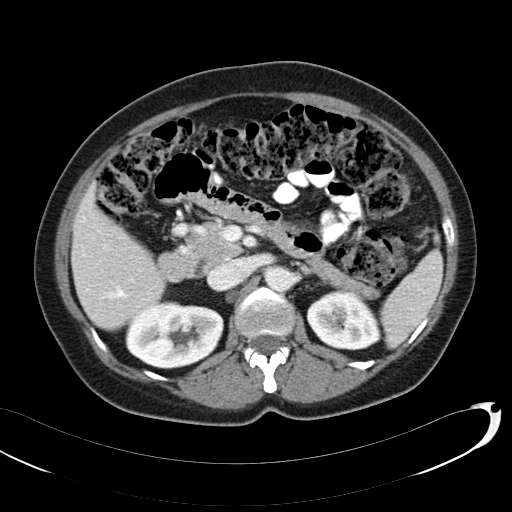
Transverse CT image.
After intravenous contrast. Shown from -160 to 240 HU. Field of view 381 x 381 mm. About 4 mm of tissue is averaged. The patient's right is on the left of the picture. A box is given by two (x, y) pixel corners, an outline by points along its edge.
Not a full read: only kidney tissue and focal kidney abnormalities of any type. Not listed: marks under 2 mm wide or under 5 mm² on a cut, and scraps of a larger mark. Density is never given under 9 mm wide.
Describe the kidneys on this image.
The right renal parenchyma is at (124, 300)-(226, 370). The left renal parenchyma is at (305, 290)-(382, 352), at the level of its upper pole.
No focal abnormality is marked in either kidney on this image.